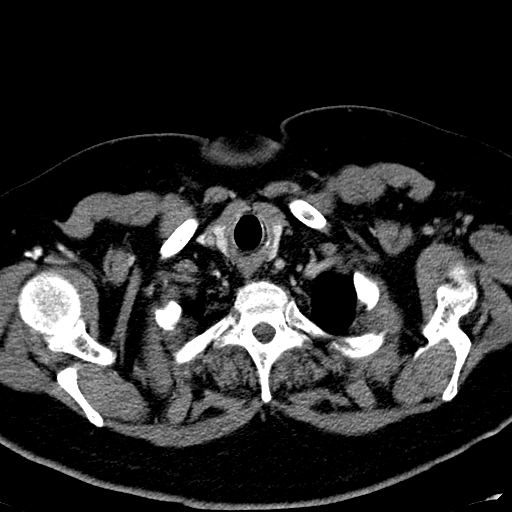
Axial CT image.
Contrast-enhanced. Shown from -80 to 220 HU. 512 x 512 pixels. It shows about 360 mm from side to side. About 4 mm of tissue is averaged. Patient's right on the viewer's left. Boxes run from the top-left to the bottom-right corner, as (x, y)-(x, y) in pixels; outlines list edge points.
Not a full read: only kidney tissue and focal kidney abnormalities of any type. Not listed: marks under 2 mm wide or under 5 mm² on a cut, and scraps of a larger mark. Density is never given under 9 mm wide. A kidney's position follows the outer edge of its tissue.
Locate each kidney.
This slice is roughly 26 cm above the level of the kidneys and shows no kidney.
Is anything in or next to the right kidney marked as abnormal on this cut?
No.
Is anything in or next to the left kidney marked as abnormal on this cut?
No.